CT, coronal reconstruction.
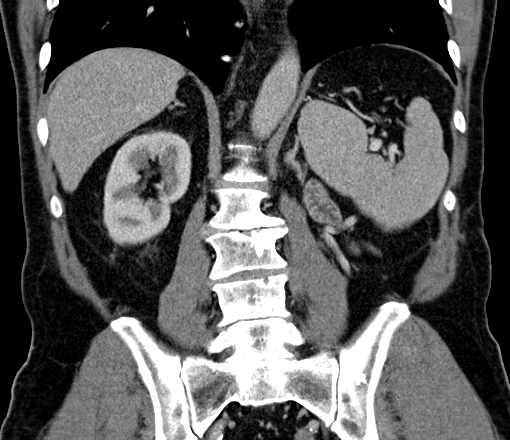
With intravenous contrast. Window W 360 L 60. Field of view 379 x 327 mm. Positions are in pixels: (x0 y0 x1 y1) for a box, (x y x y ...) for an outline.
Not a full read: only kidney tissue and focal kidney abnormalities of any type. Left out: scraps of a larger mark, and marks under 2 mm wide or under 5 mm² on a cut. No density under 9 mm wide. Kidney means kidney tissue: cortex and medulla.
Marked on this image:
Right kidney (102 129 193 246). The left renal fossa holds no kidney.
No abnormality is recorded in the right kidney on this cut.